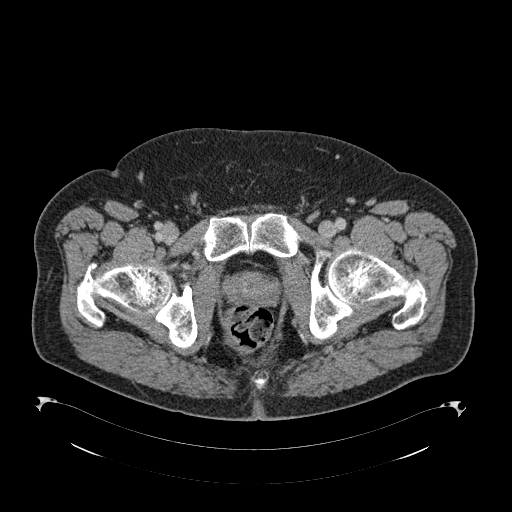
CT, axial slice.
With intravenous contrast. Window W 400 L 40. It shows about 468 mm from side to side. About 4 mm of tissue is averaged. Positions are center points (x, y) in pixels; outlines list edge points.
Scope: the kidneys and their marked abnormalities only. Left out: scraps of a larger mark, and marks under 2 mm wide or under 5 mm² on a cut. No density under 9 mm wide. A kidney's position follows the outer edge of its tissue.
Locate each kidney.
The slice lies below the level of the kidneys, by about 23 cm; no kidney tissue is cut.
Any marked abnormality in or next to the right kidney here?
No.
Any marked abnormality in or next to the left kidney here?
No.